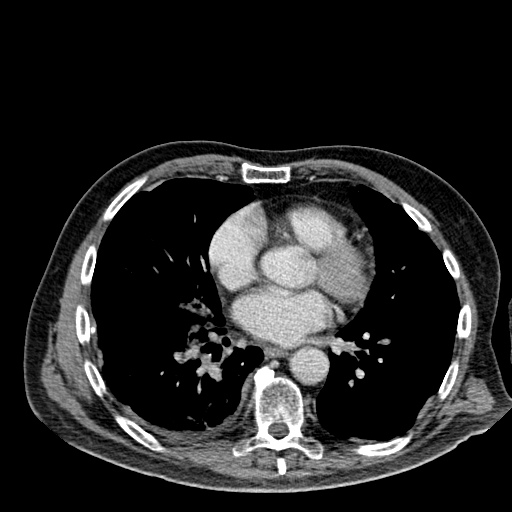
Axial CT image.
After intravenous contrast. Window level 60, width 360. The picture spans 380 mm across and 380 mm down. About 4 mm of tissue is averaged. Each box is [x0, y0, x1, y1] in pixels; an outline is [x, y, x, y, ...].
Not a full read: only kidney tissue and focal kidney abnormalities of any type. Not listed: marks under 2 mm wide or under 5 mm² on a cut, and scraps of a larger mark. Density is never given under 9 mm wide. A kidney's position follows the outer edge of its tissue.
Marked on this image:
The slice lies above the level of the kidney, by roughly 12 cm; no kidney tissue is cut.